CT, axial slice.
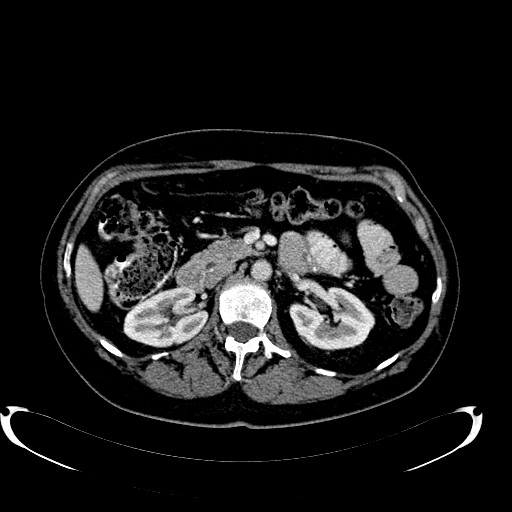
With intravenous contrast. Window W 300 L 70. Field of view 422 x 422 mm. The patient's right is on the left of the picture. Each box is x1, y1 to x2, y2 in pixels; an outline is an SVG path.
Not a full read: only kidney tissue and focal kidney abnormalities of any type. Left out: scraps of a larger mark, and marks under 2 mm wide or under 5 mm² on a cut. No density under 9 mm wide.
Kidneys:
Right kidney tissue: x1=122 y1=286 x2=209 y2=348, at the level of its mid portion. The left renal parenchyma is at x1=288 y1=285 x2=376 y2=351, cut through its mid portion.
No focal abnormality is marked in either kidney on this image.